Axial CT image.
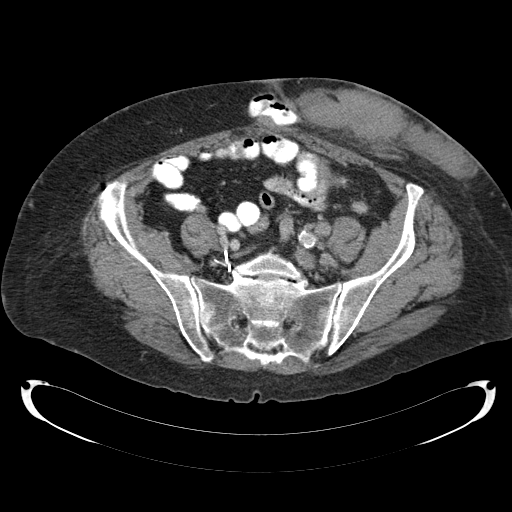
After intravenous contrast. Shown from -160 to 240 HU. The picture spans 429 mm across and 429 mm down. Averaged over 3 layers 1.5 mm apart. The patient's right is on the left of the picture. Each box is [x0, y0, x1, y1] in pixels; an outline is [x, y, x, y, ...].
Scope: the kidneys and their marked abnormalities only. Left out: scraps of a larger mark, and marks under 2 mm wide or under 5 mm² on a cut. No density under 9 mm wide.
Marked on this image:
No kidney is on this slice, which lies roughly 9 cm below the level of the kidney.